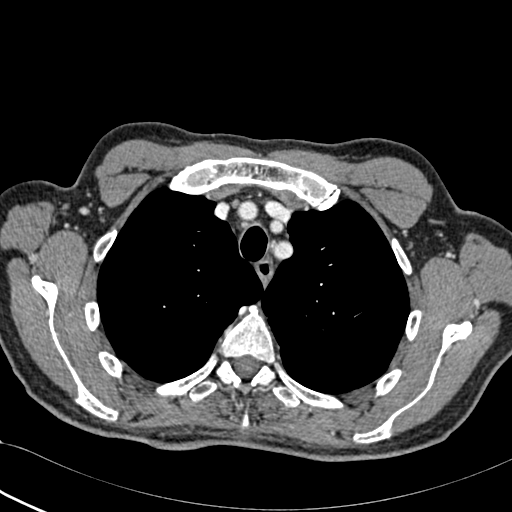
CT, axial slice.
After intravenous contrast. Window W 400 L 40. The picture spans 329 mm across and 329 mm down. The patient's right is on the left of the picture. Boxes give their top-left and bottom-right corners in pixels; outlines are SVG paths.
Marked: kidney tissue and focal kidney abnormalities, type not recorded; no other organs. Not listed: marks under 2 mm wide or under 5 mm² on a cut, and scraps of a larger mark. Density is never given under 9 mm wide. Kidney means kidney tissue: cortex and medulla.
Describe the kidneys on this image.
No kidney is on this slice, which lies about 22 cm above the level of the kidney.